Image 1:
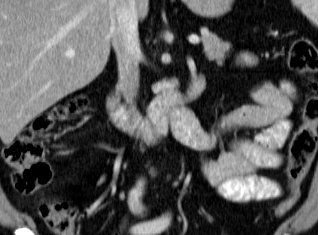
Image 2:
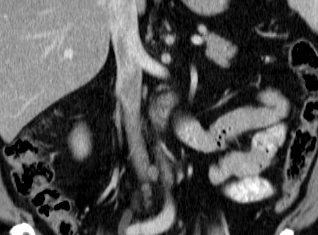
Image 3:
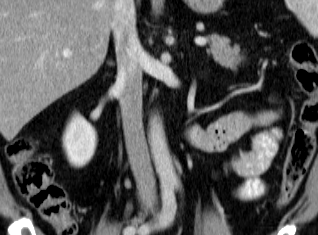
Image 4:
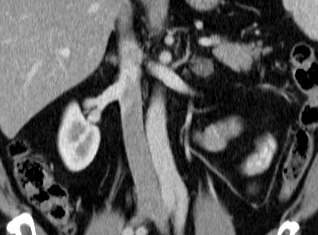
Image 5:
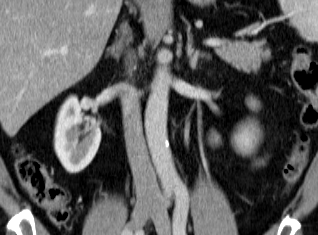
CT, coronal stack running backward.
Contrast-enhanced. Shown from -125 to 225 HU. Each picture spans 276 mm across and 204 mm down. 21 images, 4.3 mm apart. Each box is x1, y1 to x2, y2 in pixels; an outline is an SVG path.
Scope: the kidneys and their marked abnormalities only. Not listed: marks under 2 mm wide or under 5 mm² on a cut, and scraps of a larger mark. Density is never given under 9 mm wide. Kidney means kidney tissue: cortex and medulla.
Right kidney: first seen on image 2. Left kidney: first seen on image 5. On image 2, right kidney x1=69 y1=126 x2=92 y2=158. No focal abnormality is marked on images 1 to 5.
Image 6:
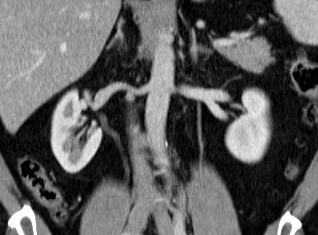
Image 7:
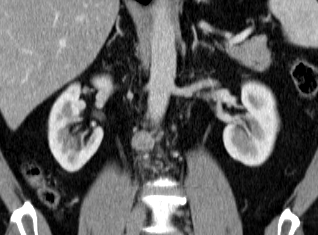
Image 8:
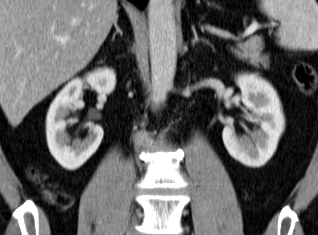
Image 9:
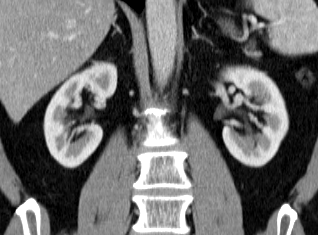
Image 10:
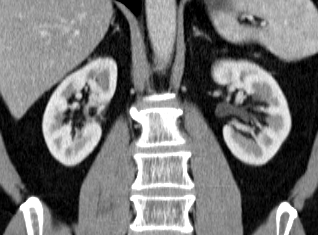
Image 10: right kidney x1=40 y1=55 x2=119 y2=169 and left kidney x1=210 y1=58 x2=293 y2=168. Images 6 to 10: no focal abnormality recorded.
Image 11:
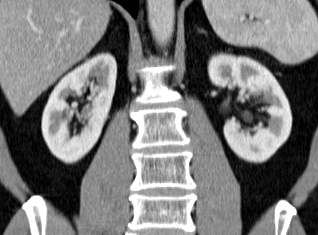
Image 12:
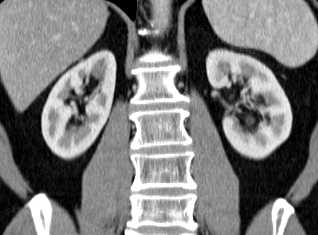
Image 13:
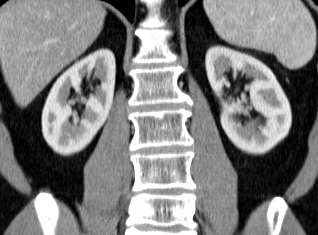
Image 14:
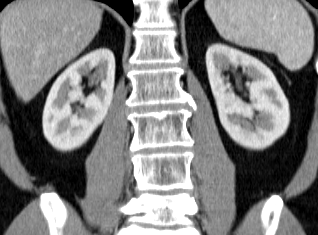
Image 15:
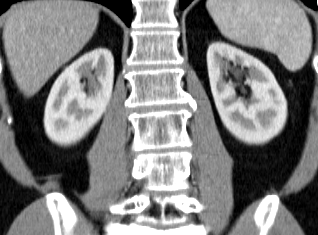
Image 14: right kidney x1=40 y1=46 x2=118 y2=153 and left kidney x1=203 y1=41 x2=292 y2=152. No focal abnormality is marked on images 11 to 15.
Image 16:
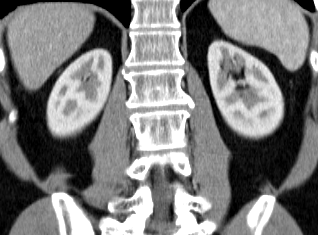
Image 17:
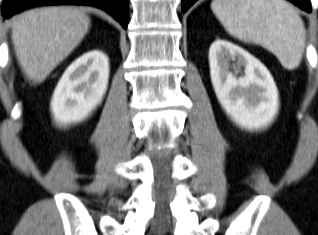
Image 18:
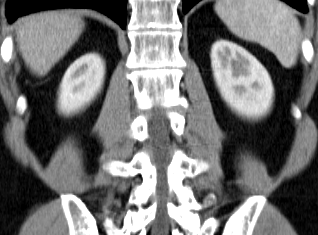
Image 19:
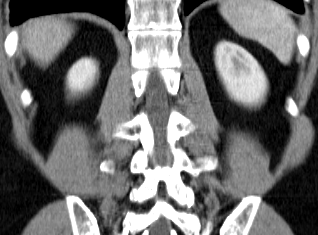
Image 19: right kidney x1=64 y1=55 x2=100 y2=98 and left kidney x1=212 y1=39 x2=270 y2=108. No focal abnormality is marked on images 16 to 19. The right kidney ends on image 19.
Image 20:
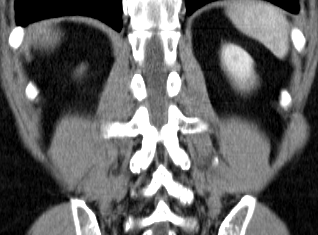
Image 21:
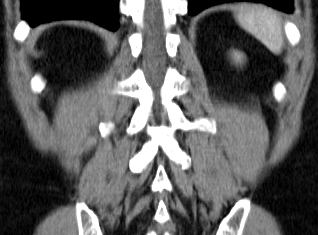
On image 21, left kidney x1=232 y1=49 x2=247 y2=63. Images 20 to 21: no focal abnormality recorded. The left kidney ends on image 21.
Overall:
The right kidney measures about 12 cm from pole to pole (tissue volume about 180 mL), with no marked focal abnormalities.
Left kidney: about 12.5 cm long, about 190 mL of kidney tissue, no marked focal abnormalities.